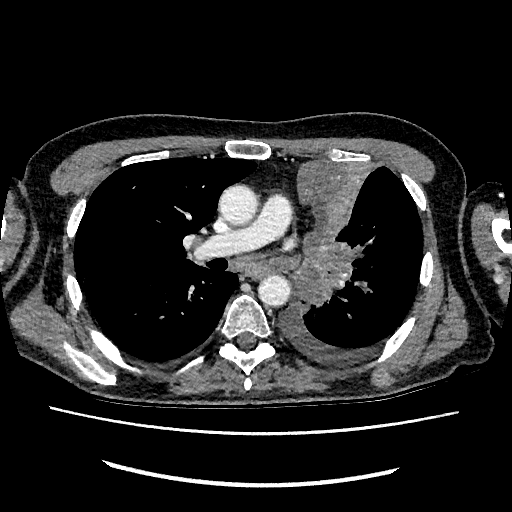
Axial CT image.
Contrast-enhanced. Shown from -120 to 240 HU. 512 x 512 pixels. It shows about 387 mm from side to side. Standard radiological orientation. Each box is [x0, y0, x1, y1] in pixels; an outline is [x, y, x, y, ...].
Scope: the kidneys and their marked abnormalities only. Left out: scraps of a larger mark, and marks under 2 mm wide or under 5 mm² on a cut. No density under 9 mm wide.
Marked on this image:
The slice lies above the level of the kidney, by about 16 cm; no kidney tissue is cut.